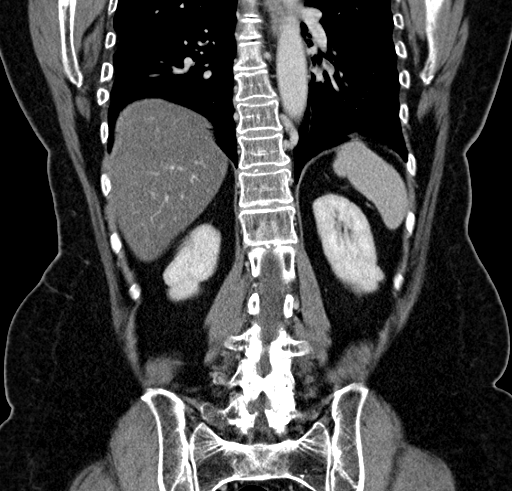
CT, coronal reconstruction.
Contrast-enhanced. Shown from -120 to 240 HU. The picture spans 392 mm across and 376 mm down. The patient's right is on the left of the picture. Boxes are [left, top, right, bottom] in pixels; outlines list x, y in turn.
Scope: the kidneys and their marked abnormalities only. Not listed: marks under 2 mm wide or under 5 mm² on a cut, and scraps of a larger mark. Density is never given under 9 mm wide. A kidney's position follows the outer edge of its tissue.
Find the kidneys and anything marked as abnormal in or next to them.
Right kidney [162, 223, 222, 302]. The left renal parenchyma is at [311, 192, 385, 292].
No lesion is recorded in either kidney on this cut.